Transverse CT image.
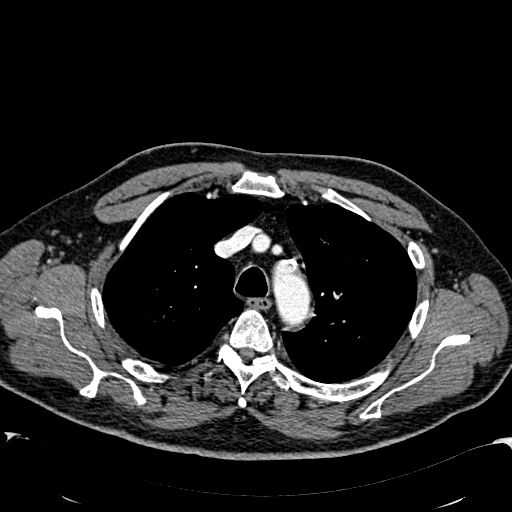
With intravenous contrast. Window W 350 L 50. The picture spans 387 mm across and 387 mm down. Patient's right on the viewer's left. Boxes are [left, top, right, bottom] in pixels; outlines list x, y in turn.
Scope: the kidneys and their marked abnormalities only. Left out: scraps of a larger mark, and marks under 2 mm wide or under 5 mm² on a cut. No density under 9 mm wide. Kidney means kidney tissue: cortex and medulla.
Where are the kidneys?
This slice is about 20 cm above the level of the kidneys and shows no kidney.
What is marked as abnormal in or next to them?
None.